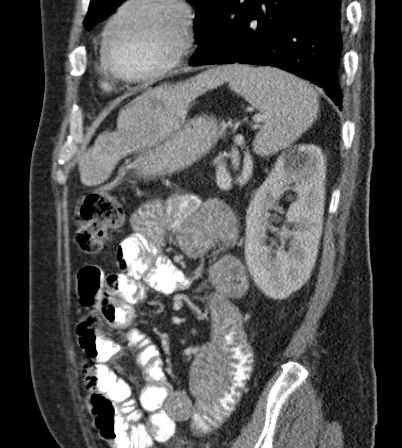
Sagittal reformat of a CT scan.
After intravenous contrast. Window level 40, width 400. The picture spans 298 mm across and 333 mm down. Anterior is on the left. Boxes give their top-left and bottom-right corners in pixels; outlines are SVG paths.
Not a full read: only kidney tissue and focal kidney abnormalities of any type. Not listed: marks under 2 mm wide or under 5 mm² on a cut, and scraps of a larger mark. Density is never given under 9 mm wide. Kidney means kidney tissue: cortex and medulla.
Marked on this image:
Left kidney tissue: outline M302 144H311L319 147L326 158V175L324 178V214L322 216V232L320 234L319 249L316 255L315 264L304 285L287 299H274L266 295L258 287L250 273L245 260L246 208L255 193L260 188V186L268 178L281 157L284 159V165L287 171L291 173L298 172L310 165L311 159L309 154L299 151L298 145Z.
[{"finding": "lesion", "kidney": "left", "site": "upper pole", "size": "23 x 20 mm", "density": "about 5 HU inside, close to water in density, hypodense to the adjacent parenchyma (70 HU)", "location": "x1=281 y1=146 x2=312 y2=174"}]